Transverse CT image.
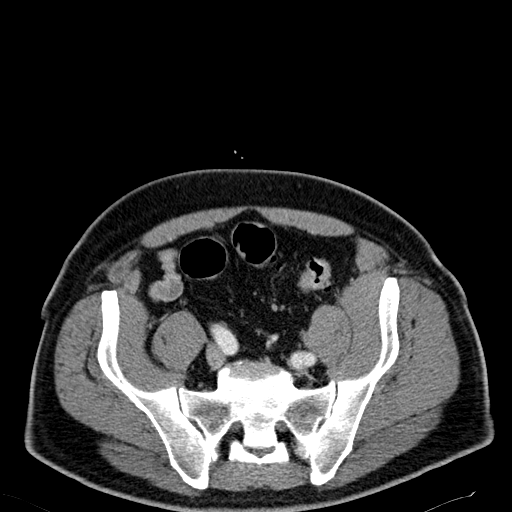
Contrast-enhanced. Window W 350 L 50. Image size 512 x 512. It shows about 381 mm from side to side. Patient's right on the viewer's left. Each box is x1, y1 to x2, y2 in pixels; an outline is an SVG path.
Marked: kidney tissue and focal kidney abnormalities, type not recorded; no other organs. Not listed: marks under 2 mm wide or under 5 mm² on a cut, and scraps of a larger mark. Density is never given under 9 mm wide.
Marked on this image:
No kidney is on this slice, which lies roughly 11 cm below the level of the kidneys.